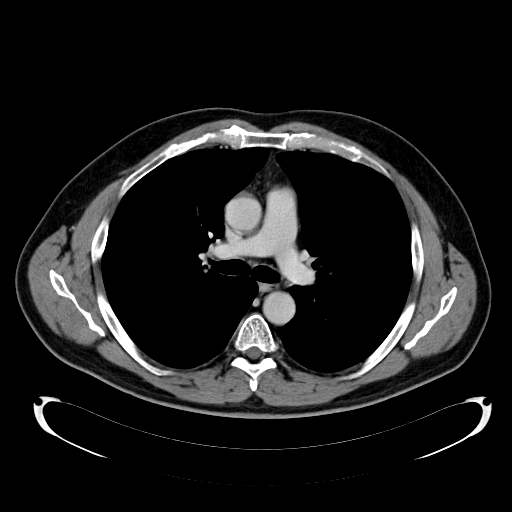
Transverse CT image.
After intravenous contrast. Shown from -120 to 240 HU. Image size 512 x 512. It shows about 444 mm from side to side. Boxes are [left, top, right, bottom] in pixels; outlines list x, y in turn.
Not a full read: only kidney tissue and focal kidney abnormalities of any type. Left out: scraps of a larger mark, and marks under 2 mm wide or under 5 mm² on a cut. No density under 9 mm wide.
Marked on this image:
The slice lies above the level of the kidneys, by roughly 18 cm; no kidney tissue is cut.